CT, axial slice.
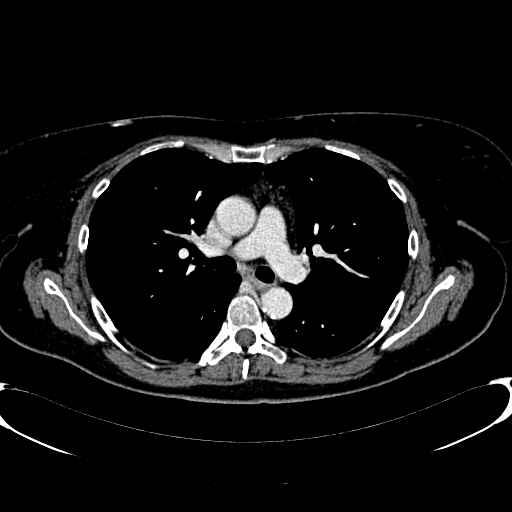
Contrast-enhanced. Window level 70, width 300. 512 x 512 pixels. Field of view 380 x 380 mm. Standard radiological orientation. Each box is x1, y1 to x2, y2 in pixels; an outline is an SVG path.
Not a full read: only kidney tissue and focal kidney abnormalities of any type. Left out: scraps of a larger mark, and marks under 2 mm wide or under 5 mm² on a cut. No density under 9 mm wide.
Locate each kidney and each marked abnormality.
The slice lies above the level of the kidney, by about 17 cm; no kidney tissue is cut.